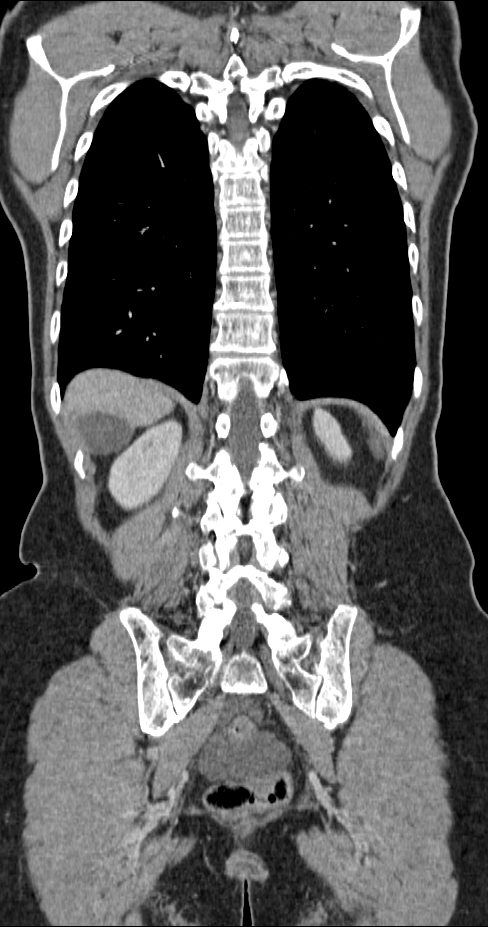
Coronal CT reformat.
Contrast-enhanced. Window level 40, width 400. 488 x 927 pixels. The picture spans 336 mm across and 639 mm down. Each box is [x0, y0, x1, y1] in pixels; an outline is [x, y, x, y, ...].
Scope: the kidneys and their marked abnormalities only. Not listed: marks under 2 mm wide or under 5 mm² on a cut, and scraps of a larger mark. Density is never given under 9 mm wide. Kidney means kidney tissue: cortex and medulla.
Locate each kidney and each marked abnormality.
Right kidney tissue: outline [166, 422, 177, 422, 180, 426, 182, 431, 180, 438, 180, 445, 178, 448, 180, 452, 175, 456, 172, 467, 166, 478, 163, 480, 158, 490, 148, 500, 137, 505, 130, 505, 128, 507, 123, 507, 117, 502, 110, 489, 109, 481, 112, 466, 118, 457, 146, 431, 148, 431, 154, 426, 159, 426]. Left kidney tissue: outline [317, 409, 323, 409, 338, 423, 344, 438, 347, 440, 346, 442, 348, 444, 348, 447, 352, 451, 352, 455, 347, 459, 337, 459, 333, 455, 331, 455, 325, 449, 326, 447, 323, 445, 323, 443, 319, 441, 320, 437, 317, 434, 317, 432, 314, 430, 313, 426, 313, 420, 317, 413, 316, 410].
No focal abnormality is marked in either kidney on this image.